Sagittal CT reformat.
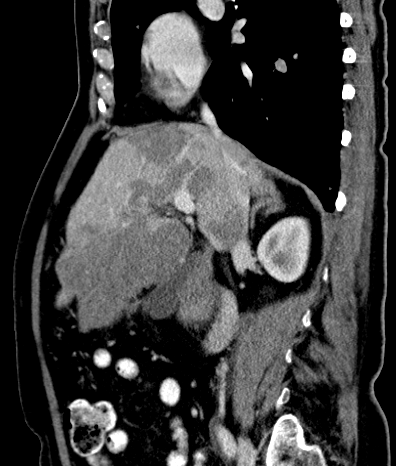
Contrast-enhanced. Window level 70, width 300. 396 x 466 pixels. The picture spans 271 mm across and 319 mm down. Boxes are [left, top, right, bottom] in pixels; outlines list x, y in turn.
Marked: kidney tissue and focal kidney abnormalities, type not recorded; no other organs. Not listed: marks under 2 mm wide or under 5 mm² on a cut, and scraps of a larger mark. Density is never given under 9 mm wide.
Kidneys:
Right kidney [255, 215, 313, 284].
No focal lesion is recorded in the right kidney on this cut.